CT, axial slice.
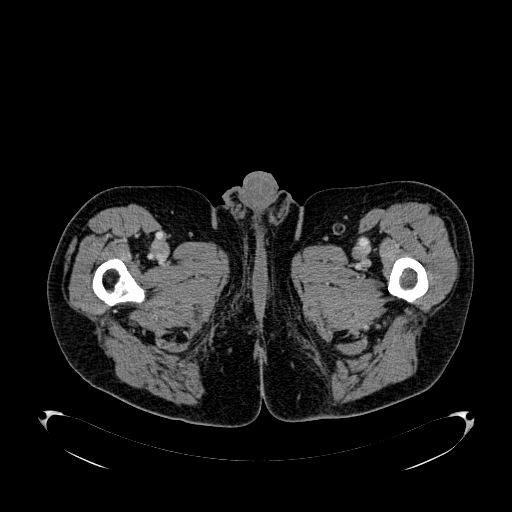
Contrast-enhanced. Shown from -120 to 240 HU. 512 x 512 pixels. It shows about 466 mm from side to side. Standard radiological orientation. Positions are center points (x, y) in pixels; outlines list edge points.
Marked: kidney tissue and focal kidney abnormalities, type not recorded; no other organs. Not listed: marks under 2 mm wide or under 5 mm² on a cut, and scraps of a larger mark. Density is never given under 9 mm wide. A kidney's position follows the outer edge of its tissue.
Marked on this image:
This slice is roughly 29 cm below the level of the kidneys and shows no kidney.